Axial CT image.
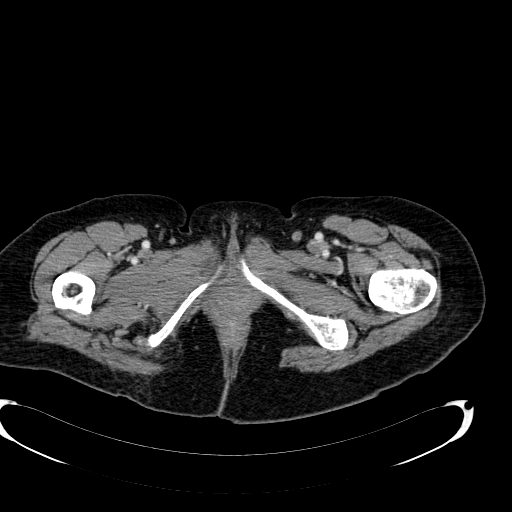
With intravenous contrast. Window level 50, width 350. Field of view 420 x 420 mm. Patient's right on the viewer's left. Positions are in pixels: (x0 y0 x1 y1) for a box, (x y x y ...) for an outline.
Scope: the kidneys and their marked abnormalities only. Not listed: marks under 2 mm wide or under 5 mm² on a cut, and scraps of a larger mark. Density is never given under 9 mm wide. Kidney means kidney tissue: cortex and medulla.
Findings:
No kidney is on this slice, which lies about 24 cm below the level of the kidneys.